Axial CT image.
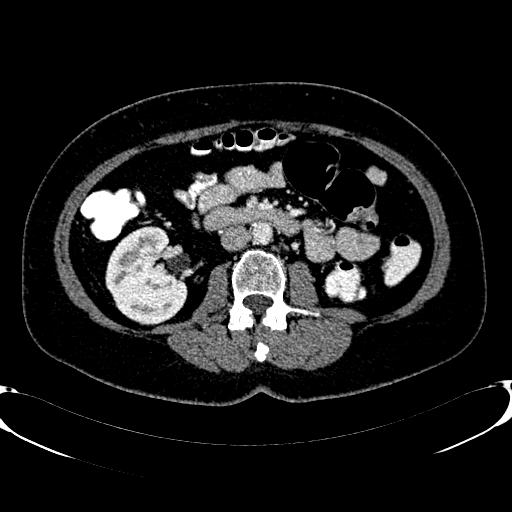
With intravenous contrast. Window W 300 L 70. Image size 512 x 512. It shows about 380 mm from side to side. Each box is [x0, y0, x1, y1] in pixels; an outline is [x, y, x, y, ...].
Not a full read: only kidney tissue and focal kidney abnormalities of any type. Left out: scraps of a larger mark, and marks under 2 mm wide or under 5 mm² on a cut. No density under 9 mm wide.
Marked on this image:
Right kidney tissue: [104, 225, 190, 327], at the level of its mid portion. The left kidney is absent.
The right kidney shows no marked focal abnormality here.